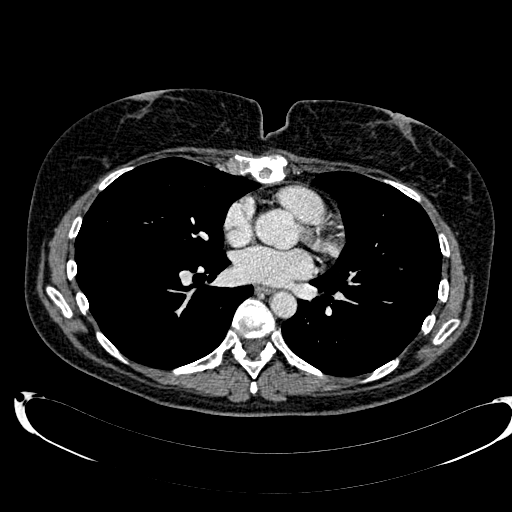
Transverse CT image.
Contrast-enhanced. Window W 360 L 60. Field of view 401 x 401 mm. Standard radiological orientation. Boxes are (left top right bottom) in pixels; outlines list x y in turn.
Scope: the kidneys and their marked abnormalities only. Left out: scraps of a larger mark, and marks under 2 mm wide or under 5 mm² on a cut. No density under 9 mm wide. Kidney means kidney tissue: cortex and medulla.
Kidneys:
No kidney is on this slice, which lies about 12 cm above the level of the kidneys.